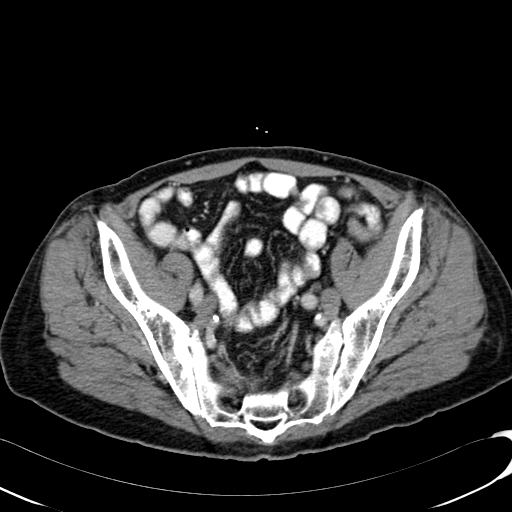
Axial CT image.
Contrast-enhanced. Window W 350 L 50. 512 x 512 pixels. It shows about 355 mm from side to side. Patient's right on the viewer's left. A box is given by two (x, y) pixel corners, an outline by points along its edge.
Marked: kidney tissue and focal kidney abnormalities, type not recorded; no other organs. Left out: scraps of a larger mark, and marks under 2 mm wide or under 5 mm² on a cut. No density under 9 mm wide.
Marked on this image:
The slice lies below the level of the kidneys, by roughly 10 cm; no kidney tissue is cut.